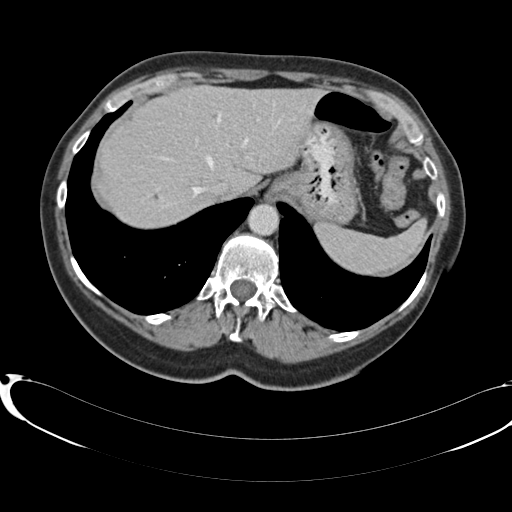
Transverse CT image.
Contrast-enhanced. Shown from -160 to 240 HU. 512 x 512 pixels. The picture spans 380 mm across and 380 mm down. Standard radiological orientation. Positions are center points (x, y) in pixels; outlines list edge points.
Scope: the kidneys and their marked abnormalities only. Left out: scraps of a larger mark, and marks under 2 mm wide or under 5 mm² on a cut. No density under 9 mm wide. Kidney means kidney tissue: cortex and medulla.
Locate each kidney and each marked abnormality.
The slice lies above the level of the kidneys, by about 4 cm; no kidney tissue is cut.